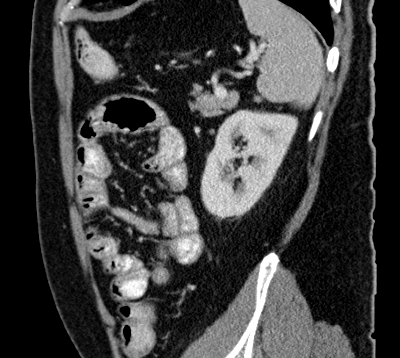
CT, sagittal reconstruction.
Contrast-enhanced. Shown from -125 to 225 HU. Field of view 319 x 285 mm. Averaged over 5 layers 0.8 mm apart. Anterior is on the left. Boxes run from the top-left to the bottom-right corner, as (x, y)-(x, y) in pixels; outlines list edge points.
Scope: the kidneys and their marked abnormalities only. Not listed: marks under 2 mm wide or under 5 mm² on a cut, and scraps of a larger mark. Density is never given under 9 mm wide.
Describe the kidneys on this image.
Left kidney tissue: (199, 109)-(299, 221).
No focal abnormality is recorded in the left kidney on this cut.